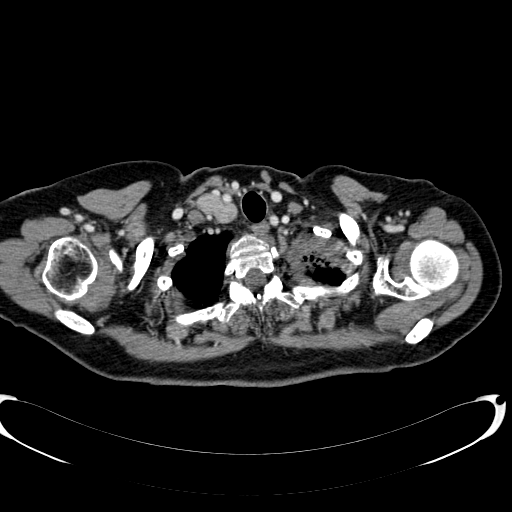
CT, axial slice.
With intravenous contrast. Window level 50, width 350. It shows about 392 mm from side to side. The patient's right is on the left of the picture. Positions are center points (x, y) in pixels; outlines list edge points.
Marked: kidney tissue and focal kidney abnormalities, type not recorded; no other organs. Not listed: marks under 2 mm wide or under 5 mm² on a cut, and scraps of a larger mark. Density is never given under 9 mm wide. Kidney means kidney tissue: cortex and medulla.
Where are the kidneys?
This slice is about 25 cm above the level of the kidneys and shows no kidney.
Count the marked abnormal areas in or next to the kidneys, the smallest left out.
None.